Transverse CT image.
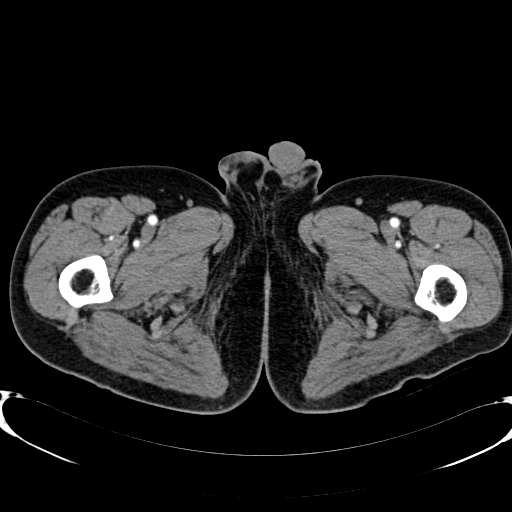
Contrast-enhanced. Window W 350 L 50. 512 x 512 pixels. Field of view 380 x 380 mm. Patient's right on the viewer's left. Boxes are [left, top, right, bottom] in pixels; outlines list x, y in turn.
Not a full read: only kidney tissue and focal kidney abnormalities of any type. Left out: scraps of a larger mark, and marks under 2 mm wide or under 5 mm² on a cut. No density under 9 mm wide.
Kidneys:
The slice lies below the level of the kidneys, by roughly 27 cm; no kidney tissue is cut.